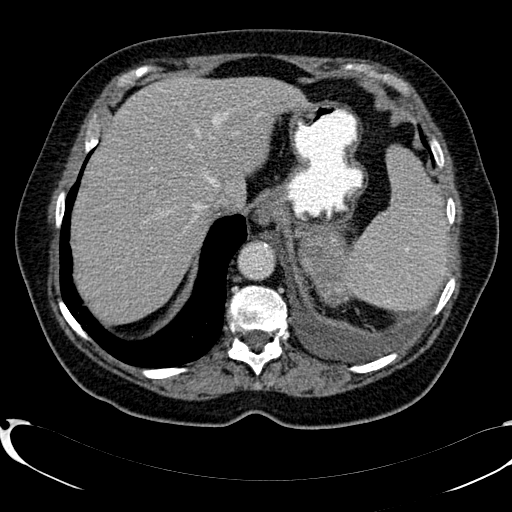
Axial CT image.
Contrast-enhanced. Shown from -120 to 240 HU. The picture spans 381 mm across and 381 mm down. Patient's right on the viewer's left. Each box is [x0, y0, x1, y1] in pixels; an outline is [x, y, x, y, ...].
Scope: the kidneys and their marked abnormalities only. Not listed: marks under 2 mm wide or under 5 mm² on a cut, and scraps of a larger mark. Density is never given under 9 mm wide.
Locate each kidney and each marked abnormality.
No right kidney on this image. No left kidney tissue is outlined on this cut, only the mass.
| Finding | Site and notes | Size | Density | Location |
|---|---|---|---|---|
| mass next to the left kidney | more likely adrenal than renal | 56 x 36 mm | average density 65 HU | outline [319, 232, 338, 234, 343, 237, 346, 244, 344, 271, 349, 291, 348, 297, 342, 303, 334, 304, 323, 301, 318, 295, 314, 283, 305, 271, 302, 264, 302, 243, 304, 239, 312, 233] |